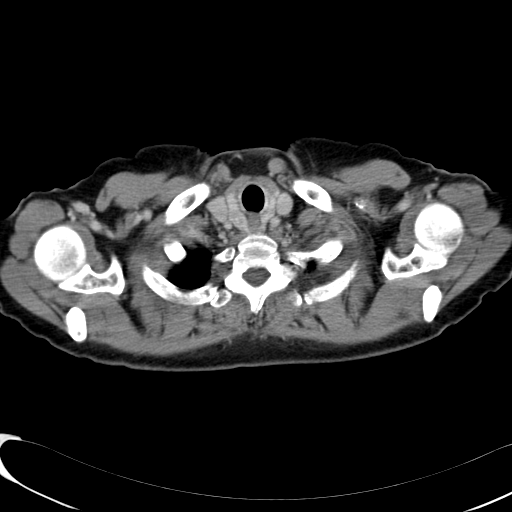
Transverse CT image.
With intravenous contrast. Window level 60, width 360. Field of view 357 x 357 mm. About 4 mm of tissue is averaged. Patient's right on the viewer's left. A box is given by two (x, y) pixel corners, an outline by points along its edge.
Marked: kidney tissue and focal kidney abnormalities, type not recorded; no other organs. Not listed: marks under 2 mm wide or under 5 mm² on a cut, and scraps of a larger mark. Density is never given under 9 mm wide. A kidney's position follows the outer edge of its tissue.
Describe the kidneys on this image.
No kidney is on this slice, which lies about 25 cm above the level of the kidneys.